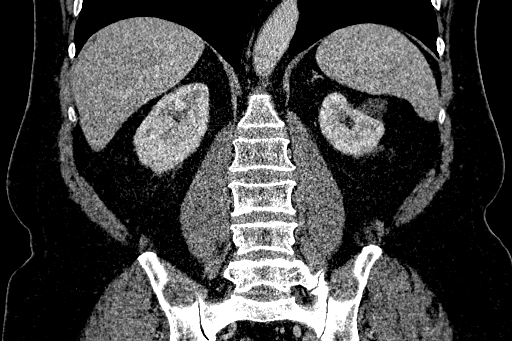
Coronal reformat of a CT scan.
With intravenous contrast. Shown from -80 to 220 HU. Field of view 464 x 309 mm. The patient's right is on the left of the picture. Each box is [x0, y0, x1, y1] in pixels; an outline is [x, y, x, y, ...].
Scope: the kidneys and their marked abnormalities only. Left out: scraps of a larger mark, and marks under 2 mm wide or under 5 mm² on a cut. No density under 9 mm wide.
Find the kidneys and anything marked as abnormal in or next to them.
The right renal parenchyma is at [132, 81, 212, 175]. Left kidney tissue: outline [331, 93, 342, 94, 347, 98, 348, 103, 351, 107, 354, 107, 382, 121, 384, 132, 382, 134, 381, 140, 379, 144, 368, 153, 359, 155, 346, 155, 338, 151, 325, 137, 322, 132, 318, 113, 322, 107, 322, 103, 325, 97].
The left kidney has a focal lesion of 26 x 17 mm, lateral part, outline [373, 99, 378, 99, 380, 101, 382, 100, 386, 101, 385, 109, 382, 111, 384, 113, 380, 117, 374, 117, 358, 110, 359, 107, 361, 107, 368, 100]; average density 5 HU, hypodense to the adjacent parenchyma (110 HU).
No focal lesion is recorded in the right kidney on this cut.